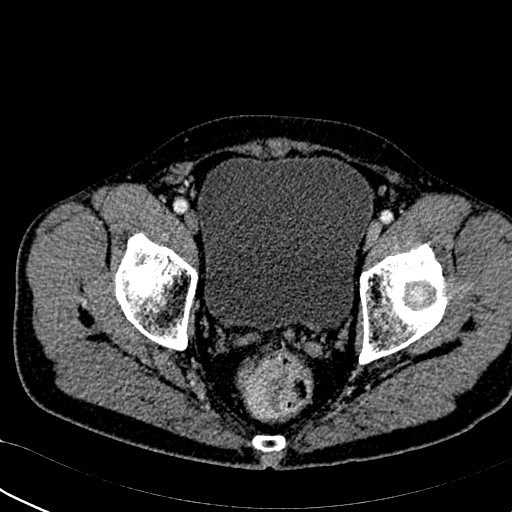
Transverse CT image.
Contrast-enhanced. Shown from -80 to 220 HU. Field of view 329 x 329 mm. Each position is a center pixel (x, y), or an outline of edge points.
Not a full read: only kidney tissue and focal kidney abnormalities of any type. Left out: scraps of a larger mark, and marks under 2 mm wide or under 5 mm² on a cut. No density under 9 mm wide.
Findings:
No kidney is on this slice, which lies roughly 15 cm below the level of the kidney.